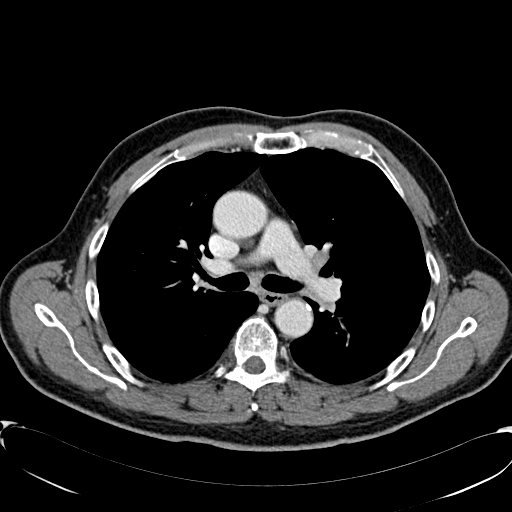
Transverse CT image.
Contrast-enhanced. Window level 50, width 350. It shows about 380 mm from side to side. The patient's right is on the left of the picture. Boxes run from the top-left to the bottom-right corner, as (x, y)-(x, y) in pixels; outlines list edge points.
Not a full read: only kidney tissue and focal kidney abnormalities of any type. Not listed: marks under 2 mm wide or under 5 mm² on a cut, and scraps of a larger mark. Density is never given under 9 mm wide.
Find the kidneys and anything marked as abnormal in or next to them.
No kidney is on this slice, which lies roughly 16 cm above the level of the kidney.